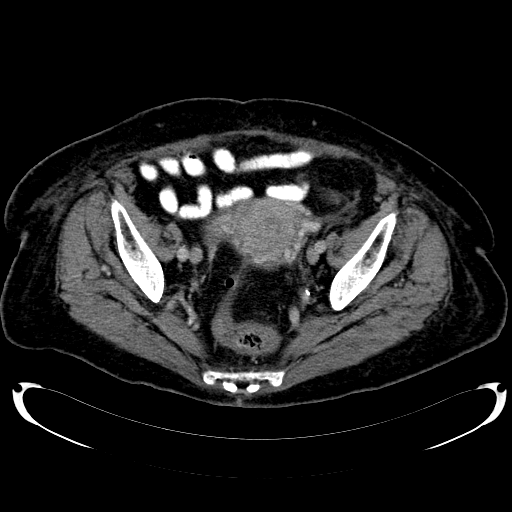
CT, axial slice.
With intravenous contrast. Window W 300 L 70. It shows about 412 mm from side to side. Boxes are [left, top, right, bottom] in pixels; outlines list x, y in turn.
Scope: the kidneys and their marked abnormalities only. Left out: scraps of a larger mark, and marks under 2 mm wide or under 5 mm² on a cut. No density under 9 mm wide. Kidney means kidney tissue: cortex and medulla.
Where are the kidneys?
No kidney is on this slice, which lies about 11 cm below the level of the kidneys.
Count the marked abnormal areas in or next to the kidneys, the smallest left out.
None.